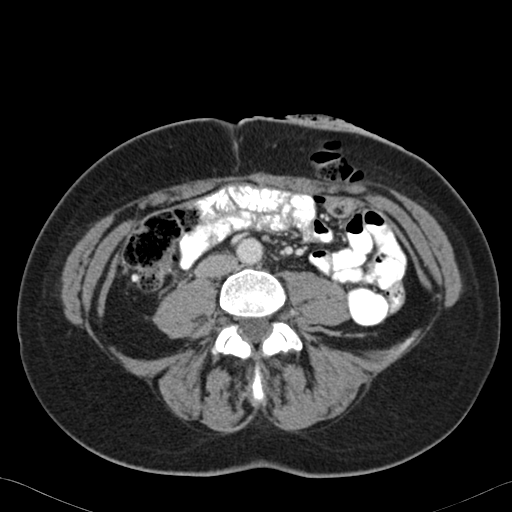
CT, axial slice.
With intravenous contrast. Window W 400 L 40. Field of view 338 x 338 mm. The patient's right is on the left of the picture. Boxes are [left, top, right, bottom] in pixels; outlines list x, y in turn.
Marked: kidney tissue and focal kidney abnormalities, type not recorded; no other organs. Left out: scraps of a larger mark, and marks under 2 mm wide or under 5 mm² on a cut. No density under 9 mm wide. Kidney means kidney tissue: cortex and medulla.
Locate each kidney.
This slice is less than 3 cm below the level of the kidneys and shows no kidney.
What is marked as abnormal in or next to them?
None.